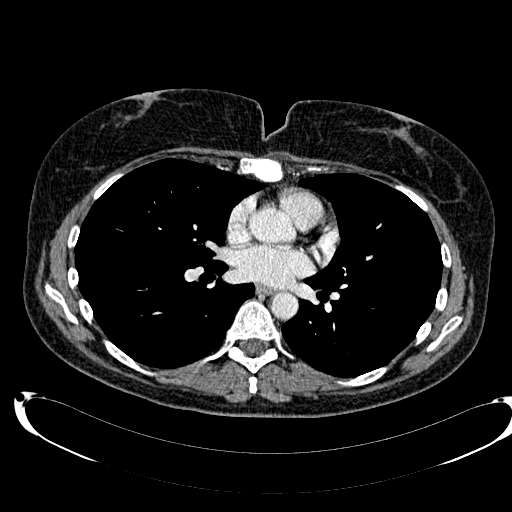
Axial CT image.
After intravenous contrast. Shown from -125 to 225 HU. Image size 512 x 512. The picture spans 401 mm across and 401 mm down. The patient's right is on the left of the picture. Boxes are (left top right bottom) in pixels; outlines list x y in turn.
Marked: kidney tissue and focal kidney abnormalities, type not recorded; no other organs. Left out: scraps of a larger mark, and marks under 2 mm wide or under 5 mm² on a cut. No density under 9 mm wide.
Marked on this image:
The slice lies above the level of the kidneys, by roughly 13 cm; no kidney tissue is cut.